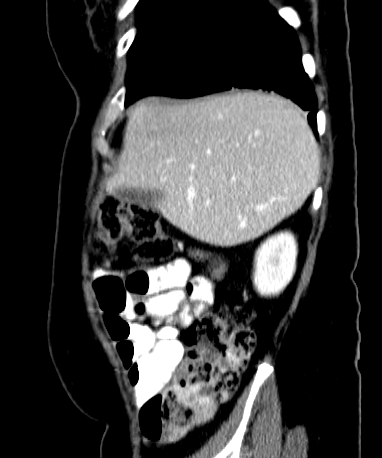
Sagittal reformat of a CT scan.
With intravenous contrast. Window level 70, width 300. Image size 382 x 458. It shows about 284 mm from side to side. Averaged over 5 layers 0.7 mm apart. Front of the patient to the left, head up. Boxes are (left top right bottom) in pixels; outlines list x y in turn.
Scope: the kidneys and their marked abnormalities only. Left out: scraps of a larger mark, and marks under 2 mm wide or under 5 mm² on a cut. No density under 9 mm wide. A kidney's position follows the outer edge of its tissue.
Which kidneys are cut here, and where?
Right kidney (252 231 299 297).
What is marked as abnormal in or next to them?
The right kidney shows no marked abnormality here.